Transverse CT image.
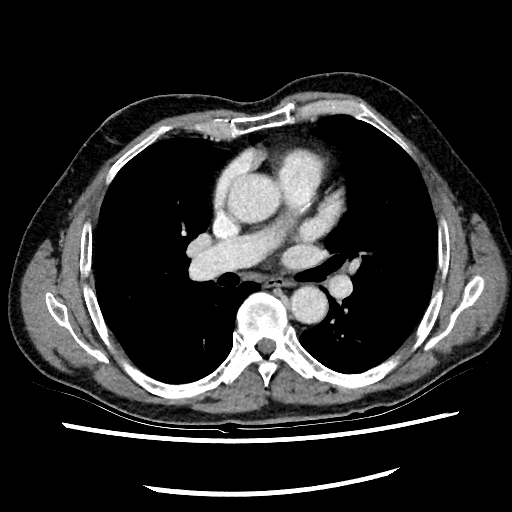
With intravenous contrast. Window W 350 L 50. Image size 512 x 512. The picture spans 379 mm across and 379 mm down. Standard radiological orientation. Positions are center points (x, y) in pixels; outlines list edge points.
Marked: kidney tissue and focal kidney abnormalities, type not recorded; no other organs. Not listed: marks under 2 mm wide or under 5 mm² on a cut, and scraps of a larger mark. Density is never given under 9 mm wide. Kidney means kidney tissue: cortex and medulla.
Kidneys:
This slice is about 15 cm above the level of the kidneys and shows no kidney.